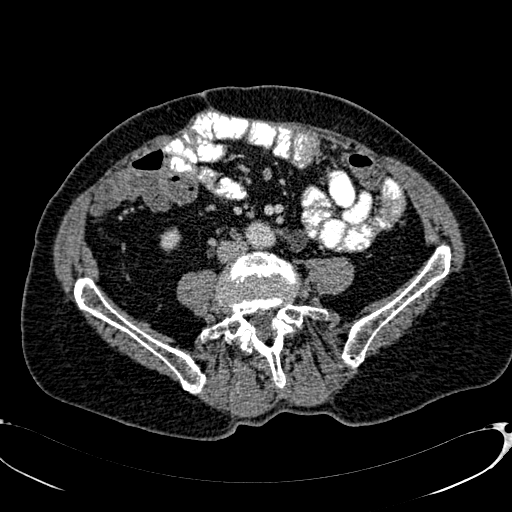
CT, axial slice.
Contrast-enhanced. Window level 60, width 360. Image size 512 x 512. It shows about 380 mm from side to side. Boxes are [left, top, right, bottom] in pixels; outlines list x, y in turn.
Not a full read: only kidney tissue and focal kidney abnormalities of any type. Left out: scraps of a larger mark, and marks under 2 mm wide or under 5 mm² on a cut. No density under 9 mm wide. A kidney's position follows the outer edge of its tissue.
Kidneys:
Right kidney tissue: outline [176, 229, 181, 233, 181, 240, 173, 249, 163, 248, 162, 240, 164, 234, 167, 231, 172, 231]. No left kidney on this image.
No focal abnormality is marked in the right kidney on this image.